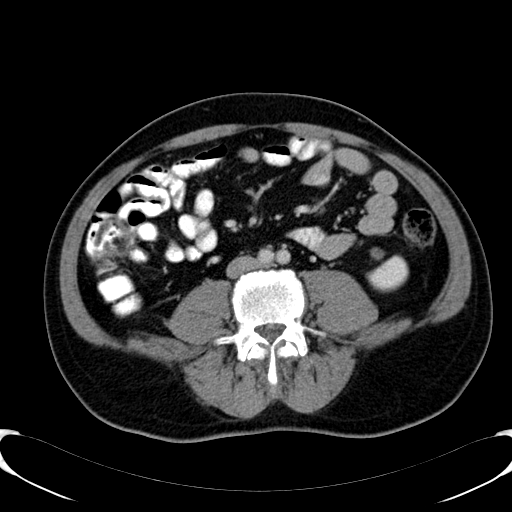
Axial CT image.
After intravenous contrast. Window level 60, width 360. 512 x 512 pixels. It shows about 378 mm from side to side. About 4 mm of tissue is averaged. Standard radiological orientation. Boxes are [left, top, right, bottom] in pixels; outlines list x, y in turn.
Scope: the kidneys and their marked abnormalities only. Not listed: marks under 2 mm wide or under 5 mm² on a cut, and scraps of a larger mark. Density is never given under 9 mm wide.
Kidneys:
The right kidney is not seen on this cut. Left kidney tissue: outline [394, 256, 402, 257, 405, 260, 406, 264, 408, 265, 408, 276, 406, 277, 404, 282, 396, 289, 391, 290, 381, 290, 372, 286, 370, 280, 368, 279, 368, 274, 376, 270, 385, 261], at the level of its lower pole.
11 x 8 mm focal abnormality of the left kidney, anteromedial part, at [370, 247, 385, 261].